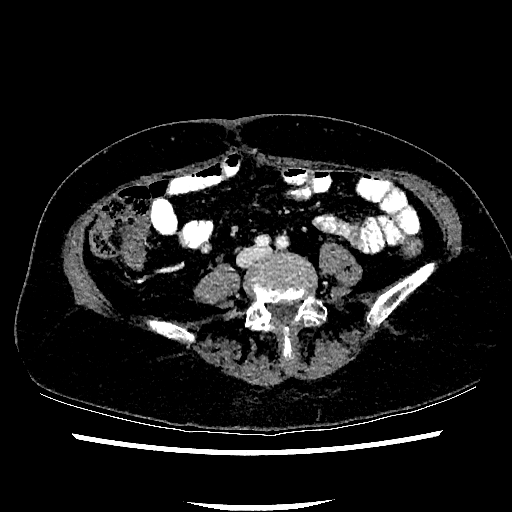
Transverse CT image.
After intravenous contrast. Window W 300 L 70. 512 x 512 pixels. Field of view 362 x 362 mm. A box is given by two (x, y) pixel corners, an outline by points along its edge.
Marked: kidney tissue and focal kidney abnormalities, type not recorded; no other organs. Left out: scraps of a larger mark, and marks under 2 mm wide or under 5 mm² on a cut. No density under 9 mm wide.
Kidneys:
The slice lies below the level of the kidneys, by less than 3 cm; no kidney tissue is cut.